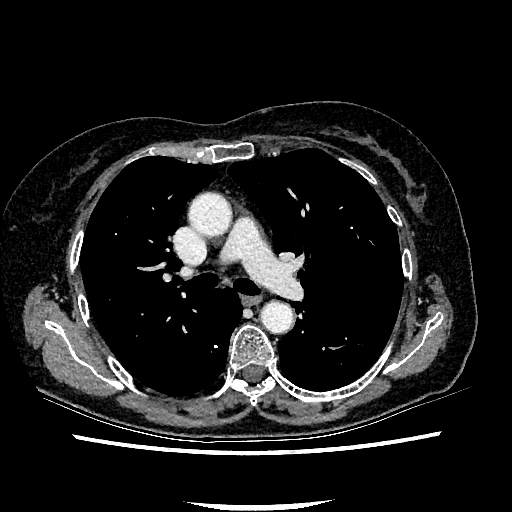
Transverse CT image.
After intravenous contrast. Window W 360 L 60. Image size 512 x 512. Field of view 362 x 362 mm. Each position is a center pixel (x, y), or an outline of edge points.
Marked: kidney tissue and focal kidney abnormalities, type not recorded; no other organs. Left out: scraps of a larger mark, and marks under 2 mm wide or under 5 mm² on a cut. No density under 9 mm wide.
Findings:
This slice is roughly 16 cm above the level of the kidneys and shows no kidney.